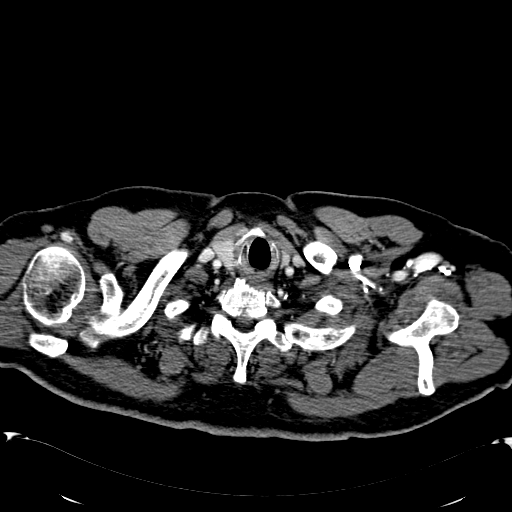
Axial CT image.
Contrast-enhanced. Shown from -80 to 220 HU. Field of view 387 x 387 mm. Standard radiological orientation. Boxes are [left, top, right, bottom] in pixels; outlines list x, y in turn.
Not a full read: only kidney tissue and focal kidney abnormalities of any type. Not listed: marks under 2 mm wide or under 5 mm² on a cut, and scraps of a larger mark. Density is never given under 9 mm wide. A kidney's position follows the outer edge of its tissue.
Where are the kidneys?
This slice is roughly 26 cm above the level of the kidneys and shows no kidney.
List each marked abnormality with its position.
None.